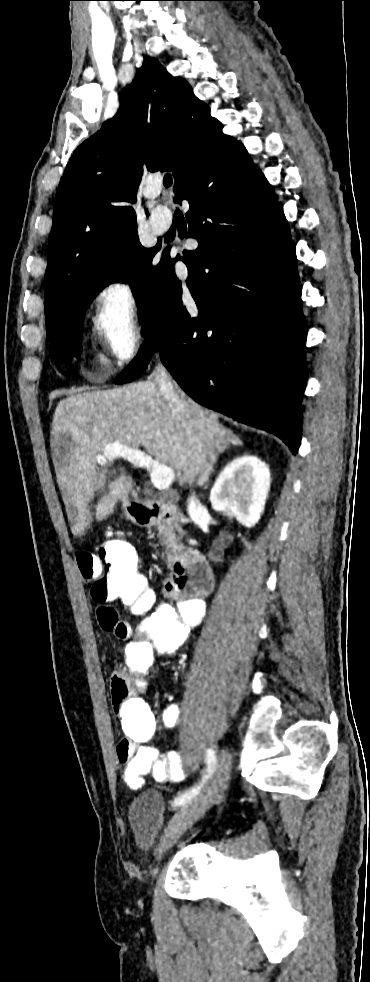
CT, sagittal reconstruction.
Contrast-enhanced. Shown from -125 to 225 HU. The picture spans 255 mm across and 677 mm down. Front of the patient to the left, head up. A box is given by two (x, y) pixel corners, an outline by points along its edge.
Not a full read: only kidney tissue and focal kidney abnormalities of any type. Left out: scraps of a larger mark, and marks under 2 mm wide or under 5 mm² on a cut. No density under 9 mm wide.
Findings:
Right kidney tissue: outline (244, 454) (254, 454) (256, 457) (265, 463) (270, 472) (270, 482) (268, 485) (267, 495) (265, 497) (261, 515) (258, 521) (252, 527) (244, 527) (236, 521) (234, 516) (230, 515) (228, 512) (214, 508) (210, 500) (210, 493) (220, 473) (233, 460) (241, 457).
No focal abnormality is marked in the right kidney on this image.